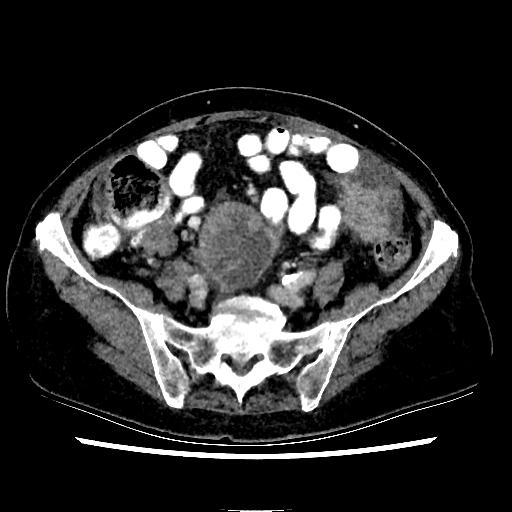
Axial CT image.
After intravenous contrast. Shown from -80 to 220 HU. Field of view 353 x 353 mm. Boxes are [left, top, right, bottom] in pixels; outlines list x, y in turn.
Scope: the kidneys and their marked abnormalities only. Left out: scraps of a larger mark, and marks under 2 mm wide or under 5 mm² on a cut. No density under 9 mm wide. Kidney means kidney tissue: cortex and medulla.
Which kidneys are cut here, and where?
The slice lies below the level of the kidneys, by about 6 cm; no kidney tissue is cut.
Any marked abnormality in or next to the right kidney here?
No.
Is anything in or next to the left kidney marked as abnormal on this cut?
No.